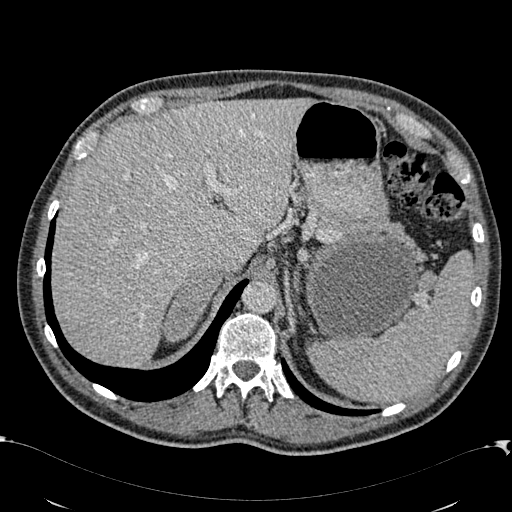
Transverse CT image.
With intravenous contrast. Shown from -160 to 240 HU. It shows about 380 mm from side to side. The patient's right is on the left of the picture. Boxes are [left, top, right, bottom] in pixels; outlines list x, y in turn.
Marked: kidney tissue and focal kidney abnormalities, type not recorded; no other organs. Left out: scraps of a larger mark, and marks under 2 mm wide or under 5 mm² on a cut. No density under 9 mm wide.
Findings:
The right kidney is not seen on this cut. No left kidney tissue is outlined on this cut, only the focal lesion.
8.3 x 7.4 cm focal lesion of the left kidney, outline [357, 233, 375, 234, 381, 236, 391, 241, 402, 250, 410, 260, 414, 269, 414, 288, 404, 311, 394, 319, 388, 326, 380, 331, 368, 335, 330, 334, 324, 332, 321, 329, 314, 315, 308, 295, 308, 279, 313, 265, 324, 249, 331, 242, 340, 235]; about 20 HU inside.